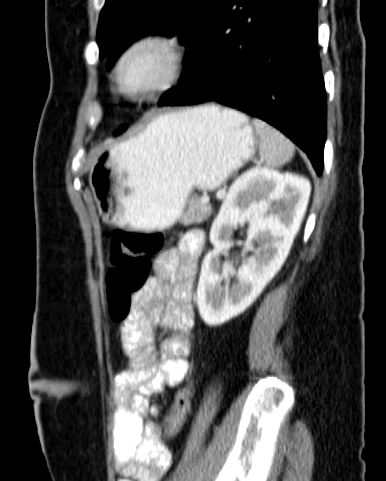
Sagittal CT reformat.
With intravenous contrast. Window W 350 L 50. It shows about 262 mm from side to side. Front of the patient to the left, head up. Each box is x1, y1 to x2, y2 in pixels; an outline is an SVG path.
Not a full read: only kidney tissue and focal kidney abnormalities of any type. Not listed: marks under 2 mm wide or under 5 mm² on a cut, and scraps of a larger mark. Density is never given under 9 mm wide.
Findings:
Left kidney tissue: x1=194 y1=165 x2=313 y2=328.
The left kidney shows no marked focal lesion here.